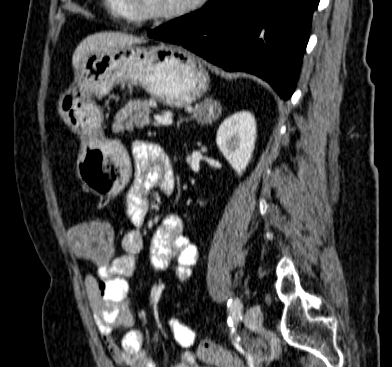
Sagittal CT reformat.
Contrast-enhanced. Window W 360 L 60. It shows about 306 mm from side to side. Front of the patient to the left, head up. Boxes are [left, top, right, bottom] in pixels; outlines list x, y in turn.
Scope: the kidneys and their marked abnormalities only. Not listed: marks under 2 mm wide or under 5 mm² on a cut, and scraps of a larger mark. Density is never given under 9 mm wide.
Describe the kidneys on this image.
Left kidney tissue: [215, 109, 258, 175].